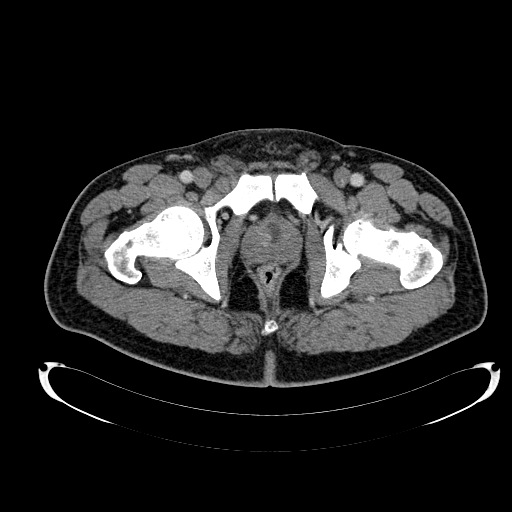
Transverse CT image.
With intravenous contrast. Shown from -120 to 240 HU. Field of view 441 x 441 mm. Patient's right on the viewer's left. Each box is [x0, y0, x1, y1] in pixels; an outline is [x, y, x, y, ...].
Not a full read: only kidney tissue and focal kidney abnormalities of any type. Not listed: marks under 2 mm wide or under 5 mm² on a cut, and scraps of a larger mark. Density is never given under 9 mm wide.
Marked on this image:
The slice lies below the level of the kidneys, by about 18 cm; no kidney tissue is cut.